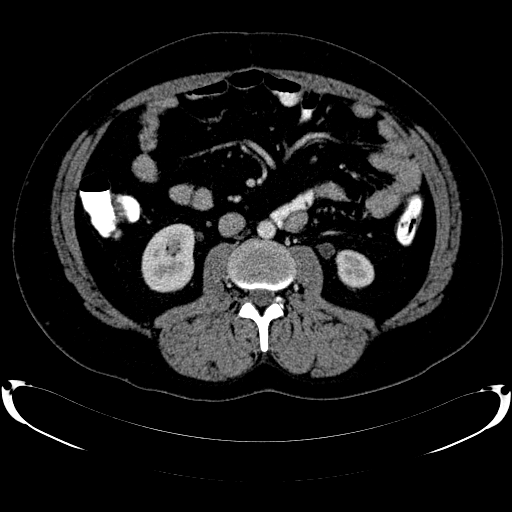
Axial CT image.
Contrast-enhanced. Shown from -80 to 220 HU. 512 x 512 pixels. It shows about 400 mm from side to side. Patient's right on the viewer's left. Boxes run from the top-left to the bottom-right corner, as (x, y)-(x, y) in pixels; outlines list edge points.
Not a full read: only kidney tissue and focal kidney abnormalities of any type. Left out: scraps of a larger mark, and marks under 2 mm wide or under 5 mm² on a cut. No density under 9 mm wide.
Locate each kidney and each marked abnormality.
Right kidney tissue: outline (174, 224) (184, 224) (190, 226) (189, 228) (195, 233) (195, 247) (193, 248) (193, 270) (191, 279) (183, 288) (178, 289) (177, 291) (166, 293) (157, 292) (154, 291) (143, 278) (143, 252) (145, 251) (148, 242) (154, 237) (156, 233) (158, 233) (160, 230) (167, 226), cut through its lower third. Left kidney tissue: outline (343, 250) (351, 250) (361, 253) (370, 261) (372, 267) (374, 268) (375, 275) (372, 283) (364, 288) (351, 288) (340, 280) (338, 275) (337, 255) (338, 252), at the level of its lower third.
No focal abnormality is marked in either kidney on this image.